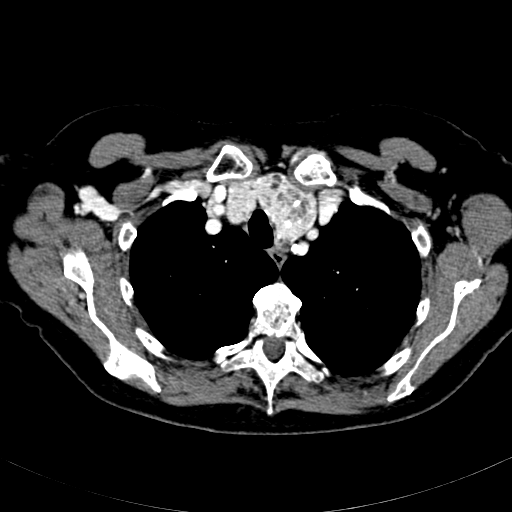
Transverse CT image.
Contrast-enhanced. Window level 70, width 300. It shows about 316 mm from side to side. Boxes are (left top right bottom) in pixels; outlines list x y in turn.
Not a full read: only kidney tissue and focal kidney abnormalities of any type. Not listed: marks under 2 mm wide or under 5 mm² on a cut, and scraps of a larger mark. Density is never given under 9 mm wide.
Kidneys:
No kidney is on this slice, which lies roughly 16 cm above the level of the kidneys.